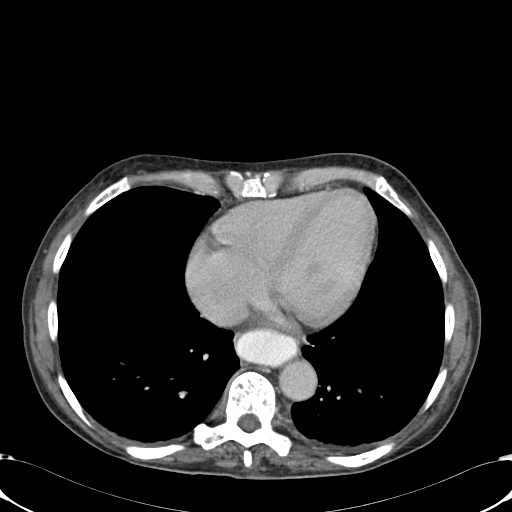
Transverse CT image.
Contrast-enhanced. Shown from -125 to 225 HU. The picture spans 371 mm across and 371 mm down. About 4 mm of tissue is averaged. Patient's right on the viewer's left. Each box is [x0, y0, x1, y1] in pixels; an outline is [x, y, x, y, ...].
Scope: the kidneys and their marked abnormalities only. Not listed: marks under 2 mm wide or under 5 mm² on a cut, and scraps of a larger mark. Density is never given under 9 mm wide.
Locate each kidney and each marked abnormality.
The slice lies above the level of the kidneys, by roughly 12 cm; no kidney tissue is cut.